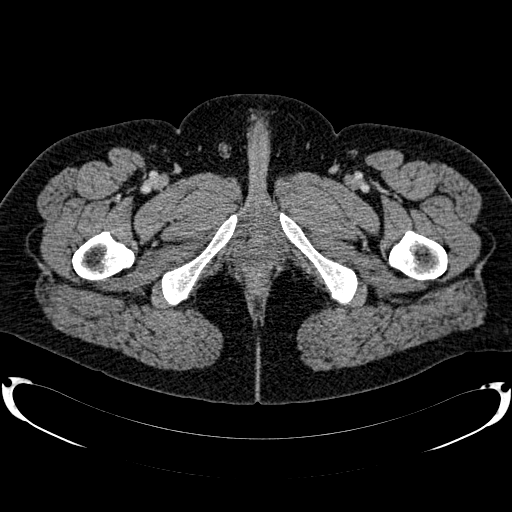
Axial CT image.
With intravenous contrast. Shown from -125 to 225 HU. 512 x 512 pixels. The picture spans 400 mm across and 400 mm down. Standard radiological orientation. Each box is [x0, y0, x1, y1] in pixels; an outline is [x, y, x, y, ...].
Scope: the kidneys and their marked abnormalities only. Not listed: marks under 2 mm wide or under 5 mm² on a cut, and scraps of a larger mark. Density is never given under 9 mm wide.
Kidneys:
No kidney is on this slice, which lies about 24 cm below the level of the kidneys.